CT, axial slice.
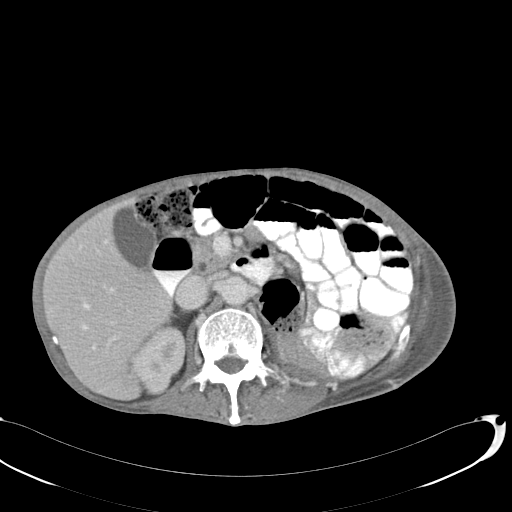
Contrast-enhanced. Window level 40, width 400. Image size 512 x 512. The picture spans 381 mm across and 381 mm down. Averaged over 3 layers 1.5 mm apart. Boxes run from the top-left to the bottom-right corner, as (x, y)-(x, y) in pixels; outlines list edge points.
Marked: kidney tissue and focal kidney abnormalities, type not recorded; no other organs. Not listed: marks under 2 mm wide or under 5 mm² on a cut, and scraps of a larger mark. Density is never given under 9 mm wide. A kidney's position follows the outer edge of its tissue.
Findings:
The right renal parenchyma is at (129, 326)-(187, 396), cut through its upper pole. No left kidney on this image.
No focal abnormality is recorded in the right kidney on this cut.